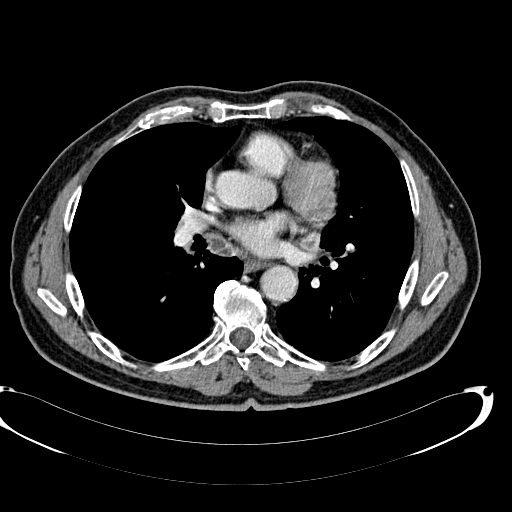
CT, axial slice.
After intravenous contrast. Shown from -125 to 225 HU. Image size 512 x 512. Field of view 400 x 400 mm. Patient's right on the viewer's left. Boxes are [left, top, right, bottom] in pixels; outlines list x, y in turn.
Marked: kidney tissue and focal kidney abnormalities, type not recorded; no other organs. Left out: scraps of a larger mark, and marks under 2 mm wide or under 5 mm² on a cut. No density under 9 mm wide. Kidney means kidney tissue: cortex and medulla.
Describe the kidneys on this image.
This slice is roughly 14 cm above the level of the kidney and shows no kidney.